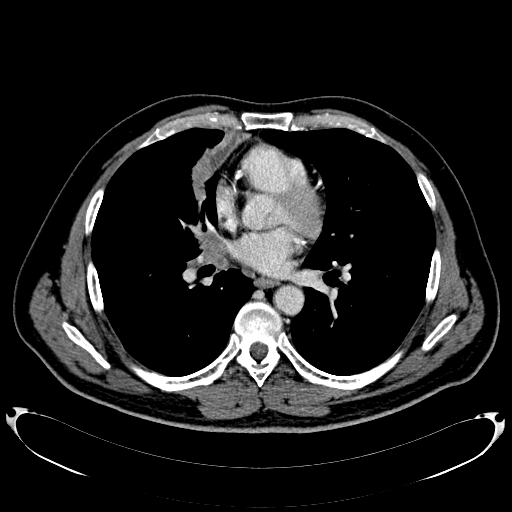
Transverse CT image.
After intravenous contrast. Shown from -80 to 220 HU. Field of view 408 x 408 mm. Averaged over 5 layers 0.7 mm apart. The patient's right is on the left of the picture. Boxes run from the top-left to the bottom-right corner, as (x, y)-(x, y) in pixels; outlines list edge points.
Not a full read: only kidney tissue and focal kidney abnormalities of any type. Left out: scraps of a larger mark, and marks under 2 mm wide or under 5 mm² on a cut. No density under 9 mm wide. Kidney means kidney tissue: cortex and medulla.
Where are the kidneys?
No kidney is on this slice, which lies roughly 15 cm above the level of the kidneys.
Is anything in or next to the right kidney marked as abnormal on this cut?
No.
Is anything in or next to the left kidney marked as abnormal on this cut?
No.